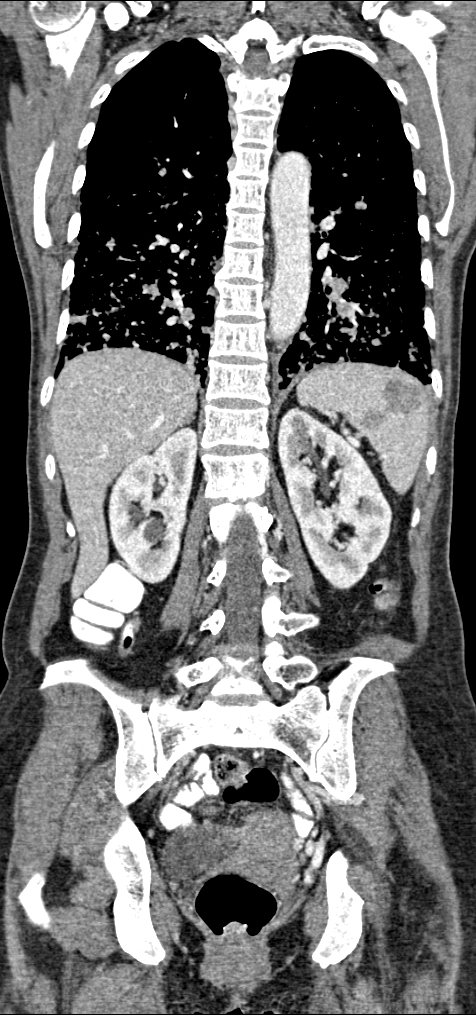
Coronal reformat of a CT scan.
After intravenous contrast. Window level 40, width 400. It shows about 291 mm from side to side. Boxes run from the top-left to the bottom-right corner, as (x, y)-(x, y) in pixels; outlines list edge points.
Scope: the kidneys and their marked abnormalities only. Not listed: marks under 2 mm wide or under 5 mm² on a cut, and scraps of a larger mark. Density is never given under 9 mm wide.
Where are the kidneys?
The right renal parenchyma is at (108, 426)-(199, 585). The left renal parenchyma is at (277, 406)-(393, 591).
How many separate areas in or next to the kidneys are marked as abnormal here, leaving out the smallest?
One.
- Focal lesion of the right kidney, 15 by 13 mm, at (142, 519)-(167, 543); average density 20 HU, near water density.
No focal abnormality is marked in the left kidney on this image.